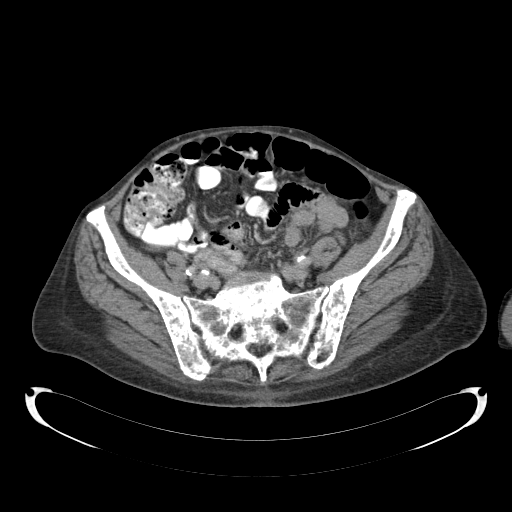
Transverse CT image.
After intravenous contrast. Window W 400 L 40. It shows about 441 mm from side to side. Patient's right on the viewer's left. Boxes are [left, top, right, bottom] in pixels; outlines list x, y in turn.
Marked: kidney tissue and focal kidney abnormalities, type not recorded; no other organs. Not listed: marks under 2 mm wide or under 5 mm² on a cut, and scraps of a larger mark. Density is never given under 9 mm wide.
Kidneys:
The slice lies below the level of the kidneys, by about 3 cm; no kidney tissue is cut.